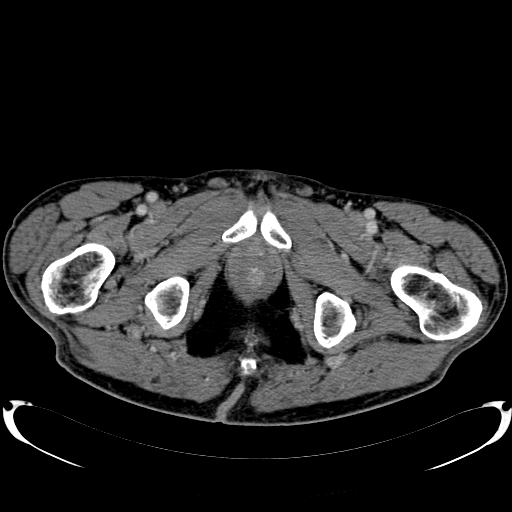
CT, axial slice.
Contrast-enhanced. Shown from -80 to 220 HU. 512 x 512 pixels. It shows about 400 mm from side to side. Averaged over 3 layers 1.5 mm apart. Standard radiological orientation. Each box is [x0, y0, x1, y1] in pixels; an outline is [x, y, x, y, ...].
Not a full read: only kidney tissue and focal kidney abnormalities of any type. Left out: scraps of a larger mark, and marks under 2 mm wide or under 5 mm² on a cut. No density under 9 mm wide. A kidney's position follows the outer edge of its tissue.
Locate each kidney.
No kidney is on this slice, which lies about 18 cm below the level of the kidneys.
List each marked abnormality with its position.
None.